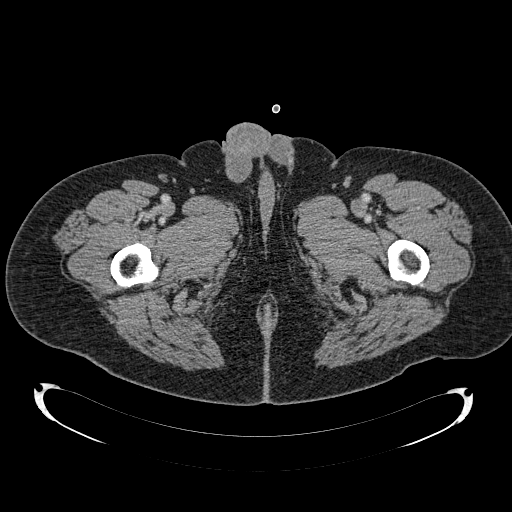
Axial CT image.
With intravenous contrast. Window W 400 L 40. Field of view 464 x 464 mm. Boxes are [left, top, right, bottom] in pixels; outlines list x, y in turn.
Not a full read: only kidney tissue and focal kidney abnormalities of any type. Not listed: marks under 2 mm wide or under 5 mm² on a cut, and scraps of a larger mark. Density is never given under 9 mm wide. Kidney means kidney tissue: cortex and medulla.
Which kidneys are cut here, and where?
The slice lies below the level of the kidneys, by about 27 cm; no kidney tissue is cut.
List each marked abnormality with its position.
None.